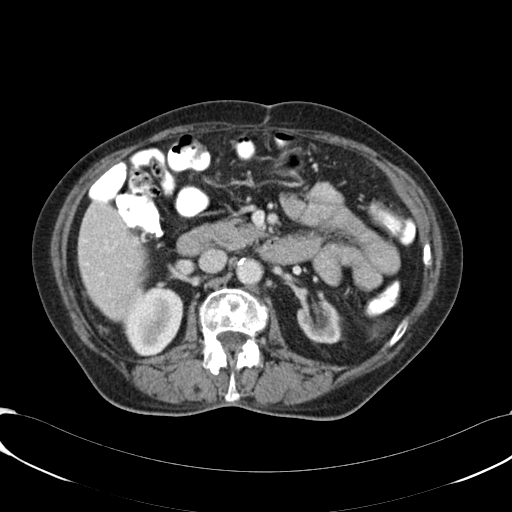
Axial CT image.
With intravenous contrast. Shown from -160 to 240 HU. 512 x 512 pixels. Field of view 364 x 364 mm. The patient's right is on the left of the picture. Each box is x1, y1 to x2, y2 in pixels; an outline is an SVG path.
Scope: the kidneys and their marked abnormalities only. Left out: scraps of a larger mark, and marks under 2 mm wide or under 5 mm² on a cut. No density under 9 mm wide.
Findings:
Right kidney x1=124 y1=286 x2=185 y2=358, cut through its upper third. The left renal parenchyma is at x1=295 y1=298 x2=343 y2=345.
No focal abnormality is recorded in either kidney on this cut.